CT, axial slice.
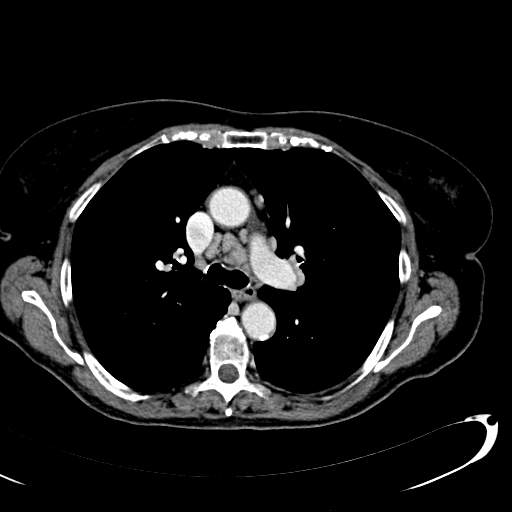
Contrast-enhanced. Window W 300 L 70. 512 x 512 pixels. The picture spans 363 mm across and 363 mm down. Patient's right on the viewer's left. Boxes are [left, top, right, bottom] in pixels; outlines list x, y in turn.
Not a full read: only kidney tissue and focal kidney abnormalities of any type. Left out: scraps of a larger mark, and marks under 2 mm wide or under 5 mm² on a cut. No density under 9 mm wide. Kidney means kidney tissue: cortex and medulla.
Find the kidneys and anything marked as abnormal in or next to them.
This slice is roughly 17 cm above the level of the kidneys and shows no kidney.